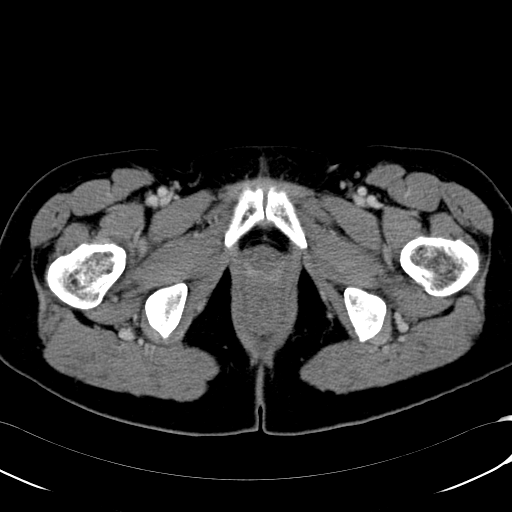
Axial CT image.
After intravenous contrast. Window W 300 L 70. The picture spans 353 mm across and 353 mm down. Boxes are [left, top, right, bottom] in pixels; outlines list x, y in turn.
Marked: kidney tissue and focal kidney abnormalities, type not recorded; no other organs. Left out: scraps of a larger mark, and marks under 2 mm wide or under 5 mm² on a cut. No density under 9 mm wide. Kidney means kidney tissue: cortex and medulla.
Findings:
This slice is about 20 cm below the level of the kidneys and shows no kidney.